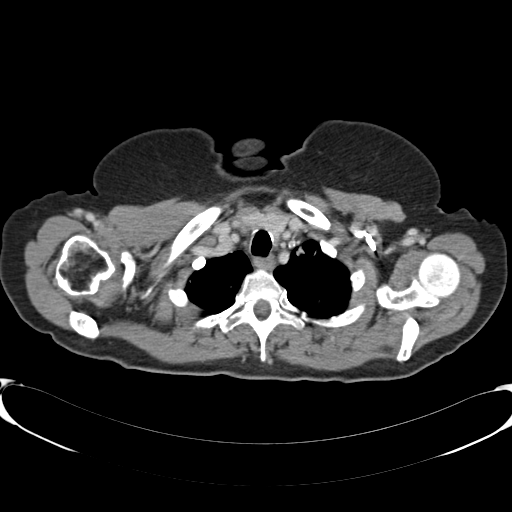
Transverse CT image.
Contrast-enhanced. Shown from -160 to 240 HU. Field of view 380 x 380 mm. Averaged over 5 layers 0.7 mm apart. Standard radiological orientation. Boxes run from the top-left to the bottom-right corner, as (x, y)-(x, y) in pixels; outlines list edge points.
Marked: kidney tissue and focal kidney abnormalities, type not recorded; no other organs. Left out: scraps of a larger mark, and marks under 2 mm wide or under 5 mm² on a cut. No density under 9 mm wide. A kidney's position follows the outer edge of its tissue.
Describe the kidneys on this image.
No kidney is on this slice, which lies about 18 cm above the level of the kidneys.